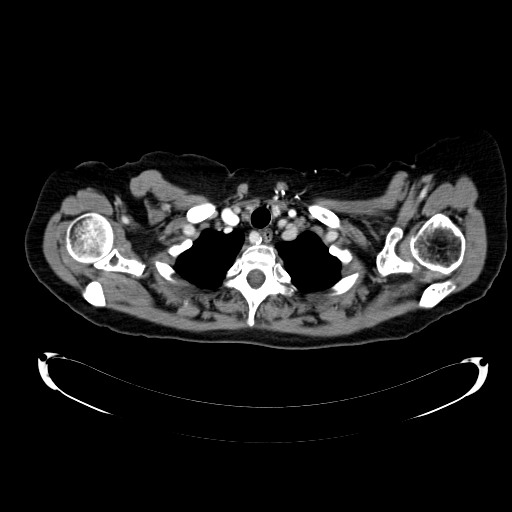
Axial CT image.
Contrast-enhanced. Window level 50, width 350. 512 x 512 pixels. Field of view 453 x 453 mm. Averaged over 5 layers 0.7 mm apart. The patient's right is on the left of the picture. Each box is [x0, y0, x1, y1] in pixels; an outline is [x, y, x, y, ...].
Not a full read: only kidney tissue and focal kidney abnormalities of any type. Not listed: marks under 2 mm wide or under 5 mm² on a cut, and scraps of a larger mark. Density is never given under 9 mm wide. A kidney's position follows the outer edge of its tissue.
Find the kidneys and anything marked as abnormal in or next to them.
This slice is roughly 25 cm above the level of the kidneys and shows no kidney.